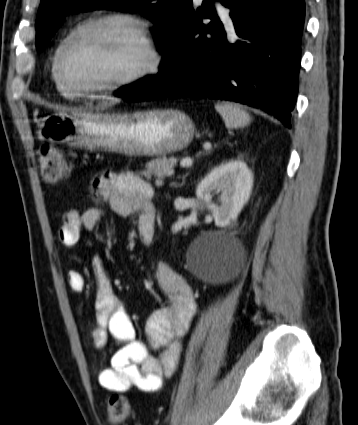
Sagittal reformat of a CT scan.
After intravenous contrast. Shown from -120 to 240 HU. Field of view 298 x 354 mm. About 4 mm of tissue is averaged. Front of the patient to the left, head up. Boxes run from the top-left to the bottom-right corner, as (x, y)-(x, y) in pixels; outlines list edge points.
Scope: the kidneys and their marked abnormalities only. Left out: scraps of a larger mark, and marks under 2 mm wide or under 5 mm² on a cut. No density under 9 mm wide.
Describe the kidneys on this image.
Left kidney tissue: outline (233, 160) (242, 160) (252, 170) (254, 178) (251, 187) (251, 196) (230, 225) (214, 225) (215, 221) (211, 213) (211, 209) (219, 200) (221, 194) (218, 191) (214, 191) (212, 193) (210, 200) (207, 201) (199, 199) (196, 195) (196, 191) (200, 181) (210, 170).
The left kidney has an abnormality of 53 x 47 mm, outline (202, 231) (226, 231) (235, 234) (241, 241) (247, 252) (247, 259) (243, 271) (236, 279) (223, 285) (214, 285) (201, 281) (185, 269) (186, 253) (190, 244); about 5 HU inside, near water density. Abnormality of the left kidney, at (193, 201)-(207, 214); only its edge is cut here.
Impression: two marked abnormalities on this image.